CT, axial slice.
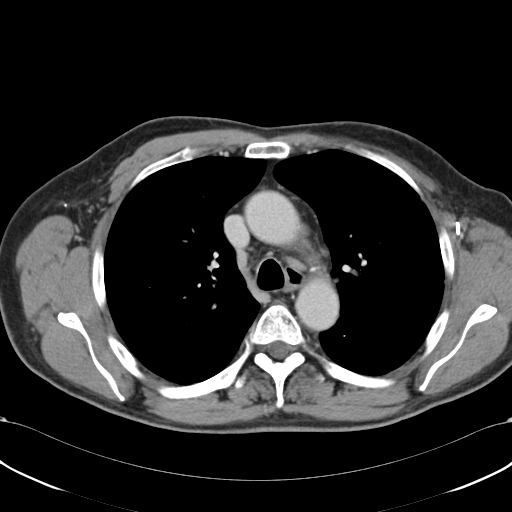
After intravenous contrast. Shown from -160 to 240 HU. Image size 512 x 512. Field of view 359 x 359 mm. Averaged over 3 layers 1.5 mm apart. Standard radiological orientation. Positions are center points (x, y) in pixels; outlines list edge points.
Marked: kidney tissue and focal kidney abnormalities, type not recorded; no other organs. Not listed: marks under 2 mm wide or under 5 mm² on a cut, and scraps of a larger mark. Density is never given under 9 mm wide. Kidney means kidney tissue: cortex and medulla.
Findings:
No kidney is on this slice, which lies roughly 20 cm above the level of the kidneys.